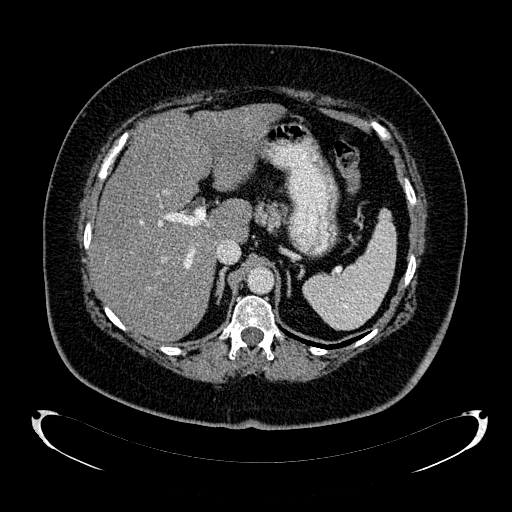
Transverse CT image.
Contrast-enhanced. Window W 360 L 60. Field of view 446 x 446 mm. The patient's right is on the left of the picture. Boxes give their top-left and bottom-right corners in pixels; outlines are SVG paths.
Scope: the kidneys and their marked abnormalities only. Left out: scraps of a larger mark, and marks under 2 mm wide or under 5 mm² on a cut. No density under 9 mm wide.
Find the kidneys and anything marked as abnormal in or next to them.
This slice is less than 3 cm above the level of the kidneys and shows no kidney.